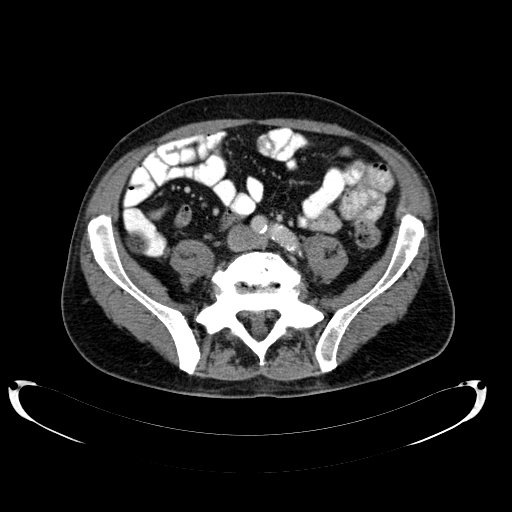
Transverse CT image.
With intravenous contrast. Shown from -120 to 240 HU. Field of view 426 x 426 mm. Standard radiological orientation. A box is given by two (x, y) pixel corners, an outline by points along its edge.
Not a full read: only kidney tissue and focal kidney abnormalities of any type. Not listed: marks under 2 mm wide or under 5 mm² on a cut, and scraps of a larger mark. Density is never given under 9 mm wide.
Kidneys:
No kidney is on this slice, which lies roughly 4 cm below the level of the kidneys.